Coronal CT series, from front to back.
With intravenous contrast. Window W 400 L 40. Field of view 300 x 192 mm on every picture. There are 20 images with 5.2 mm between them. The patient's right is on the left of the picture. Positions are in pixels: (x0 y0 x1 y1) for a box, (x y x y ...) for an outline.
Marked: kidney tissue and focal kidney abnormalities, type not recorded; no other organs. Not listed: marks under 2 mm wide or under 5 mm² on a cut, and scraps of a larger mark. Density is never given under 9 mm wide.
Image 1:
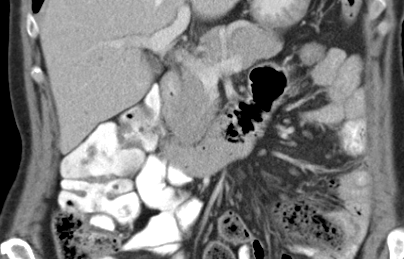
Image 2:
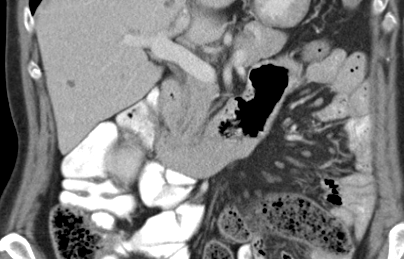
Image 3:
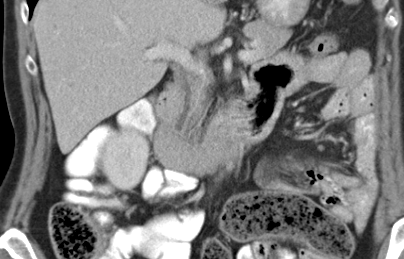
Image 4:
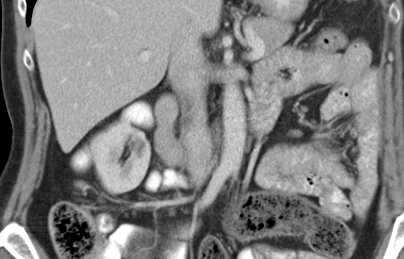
Right kidney: first seen on image 2. On image 2, right kidney (112 146 145 184). No lesion is marked on images 1 to 4.
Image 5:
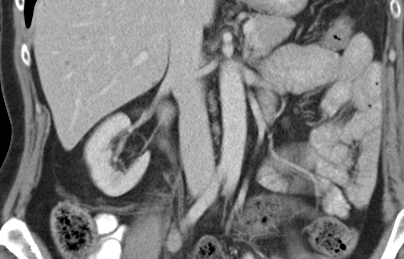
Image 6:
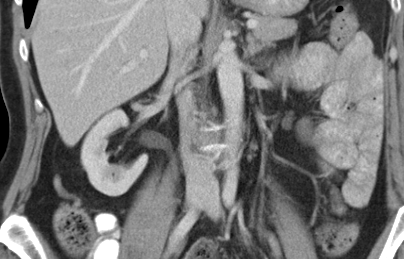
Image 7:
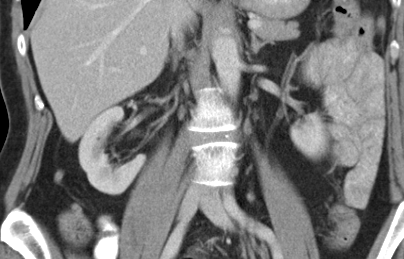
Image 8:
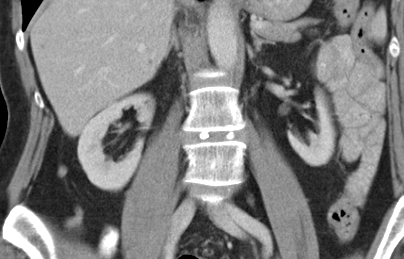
Left kidney: first seen on image 7. On image 7, right kidney (77 104 147 197) and left kidney (290 111 329 160). Images 5 to 8: no lesion recorded.
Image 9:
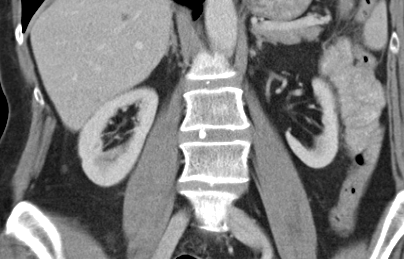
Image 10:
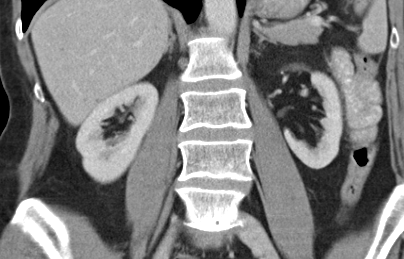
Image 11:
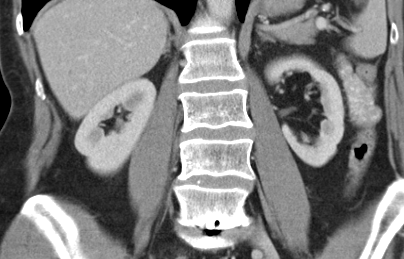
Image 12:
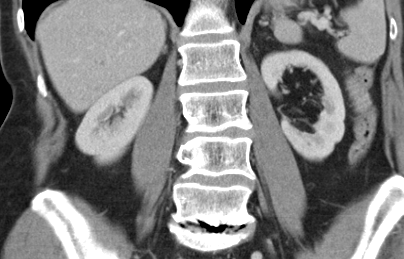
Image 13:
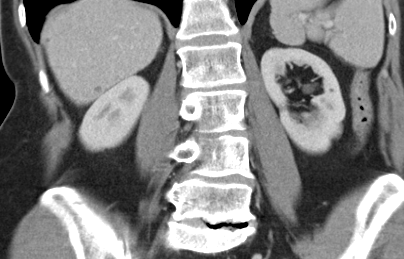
Image 13: right kidney (78 73 151 151) and left kidney (259 46 347 155). Images 9 to 13: no lesion recorded.
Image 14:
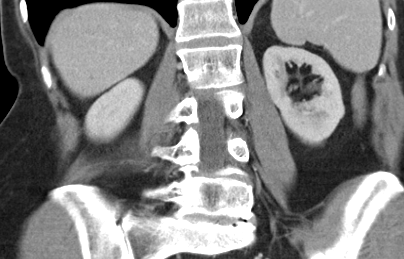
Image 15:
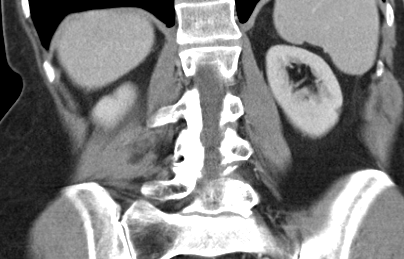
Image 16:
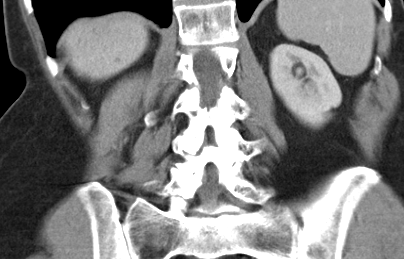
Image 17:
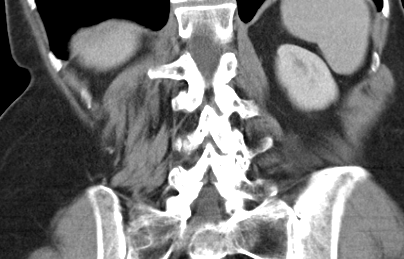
On image 14, right kidney (84 77 146 143) and left kidney (261 43 346 146). Images 14 to 17: no lesion recorded. The right kidney ends on image 15.
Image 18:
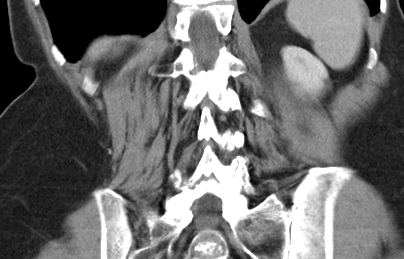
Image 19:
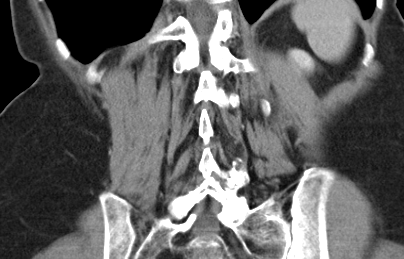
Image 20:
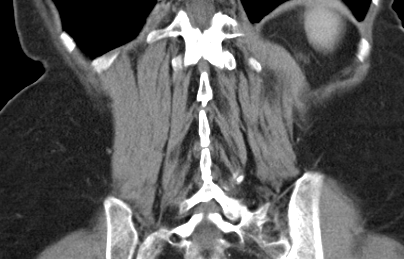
On image 18, left kidney (280 44 330 100). No lesion is marked on images 18 to 20. The left kidney ends on image 19.
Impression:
The right kidney measures about 10 cm from pole to pole (tissue volume about 110 mL), with no marked lesions.
The left kidney measures about 10.5 cm from pole to pole (tissue volume about 100 mL), with no marked lesions.